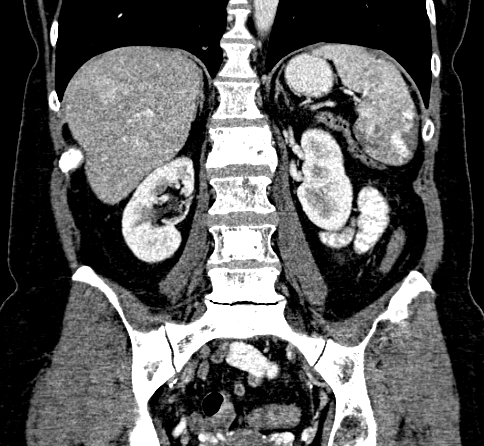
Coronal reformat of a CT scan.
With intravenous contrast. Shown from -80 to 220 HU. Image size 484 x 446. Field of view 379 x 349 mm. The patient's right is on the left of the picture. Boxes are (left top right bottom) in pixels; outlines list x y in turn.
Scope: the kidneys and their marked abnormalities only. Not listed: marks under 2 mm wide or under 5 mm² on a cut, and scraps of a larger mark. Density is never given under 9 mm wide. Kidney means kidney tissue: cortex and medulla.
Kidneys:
The right renal parenchyma is at (120 156 196 262). Left kidney (295 128 355 231).
No focal abnormality is marked in either kidney on this image.